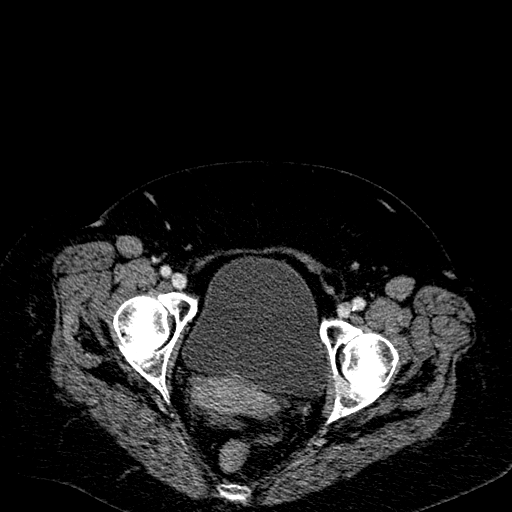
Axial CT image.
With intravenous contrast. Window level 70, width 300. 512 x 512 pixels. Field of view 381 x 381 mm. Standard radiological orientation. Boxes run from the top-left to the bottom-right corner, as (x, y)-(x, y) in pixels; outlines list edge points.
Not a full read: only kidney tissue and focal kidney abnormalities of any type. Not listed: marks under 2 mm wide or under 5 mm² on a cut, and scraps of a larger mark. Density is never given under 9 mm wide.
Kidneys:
The slice lies below the level of the kidneys, by roughly 15 cm; no kidney tissue is cut.